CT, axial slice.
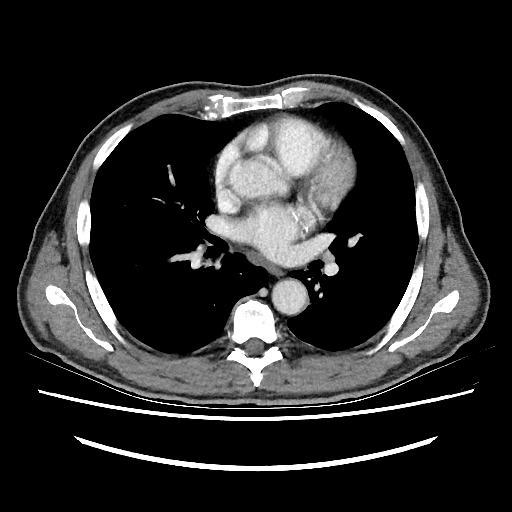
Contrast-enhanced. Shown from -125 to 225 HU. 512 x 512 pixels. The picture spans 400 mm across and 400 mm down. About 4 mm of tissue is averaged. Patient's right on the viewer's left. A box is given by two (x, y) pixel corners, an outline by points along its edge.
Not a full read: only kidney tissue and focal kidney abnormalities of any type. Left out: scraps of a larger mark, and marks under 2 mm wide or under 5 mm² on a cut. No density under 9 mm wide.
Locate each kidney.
This slice is about 11 cm above the level of the kidneys and shows no kidney.
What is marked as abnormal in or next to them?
None.